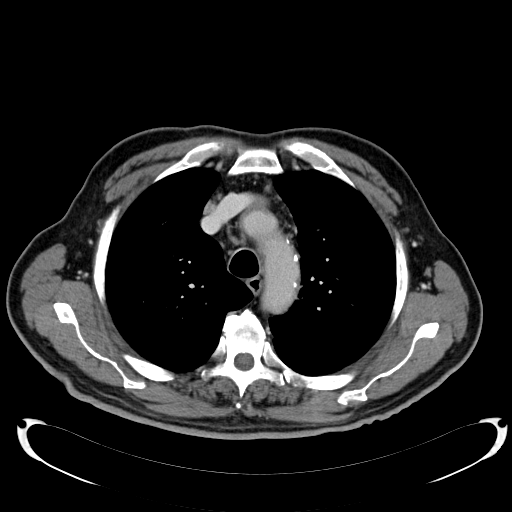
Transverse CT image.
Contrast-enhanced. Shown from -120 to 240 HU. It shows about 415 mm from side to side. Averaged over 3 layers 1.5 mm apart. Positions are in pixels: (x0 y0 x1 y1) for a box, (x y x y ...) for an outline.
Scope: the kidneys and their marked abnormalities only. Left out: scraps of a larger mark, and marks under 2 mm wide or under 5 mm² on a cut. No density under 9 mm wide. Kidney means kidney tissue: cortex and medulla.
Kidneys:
This slice is roughly 24 cm above the level of the kidneys and shows no kidney.